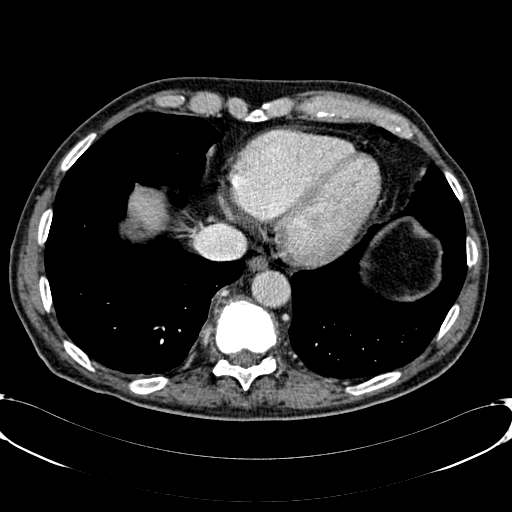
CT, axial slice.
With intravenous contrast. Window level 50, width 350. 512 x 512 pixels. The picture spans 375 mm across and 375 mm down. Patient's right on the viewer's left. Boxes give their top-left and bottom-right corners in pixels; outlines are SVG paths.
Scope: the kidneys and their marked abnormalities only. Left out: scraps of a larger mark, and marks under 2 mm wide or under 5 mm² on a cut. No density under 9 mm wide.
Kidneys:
The slice lies above the level of the kidneys, by roughly 7 cm; no kidney tissue is cut.